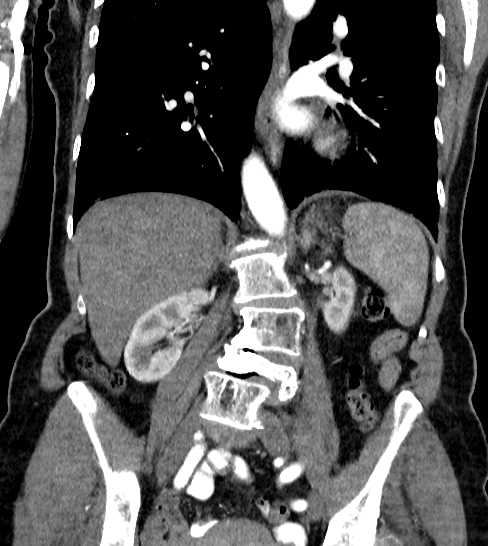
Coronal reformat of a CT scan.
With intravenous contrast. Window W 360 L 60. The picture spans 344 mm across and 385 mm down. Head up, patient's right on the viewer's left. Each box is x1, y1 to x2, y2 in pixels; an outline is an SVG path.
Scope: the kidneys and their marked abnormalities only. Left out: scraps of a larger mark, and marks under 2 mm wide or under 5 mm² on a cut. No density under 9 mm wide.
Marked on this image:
Right kidney tissue: outline M199 290H205L209 294V297L207 301L198 308L197 313L194 311L191 313L193 316V327L176 336L177 339L183 341V346L175 366L167 374L153 381H141L130 374L125 365V347L132 333L133 327L139 321V319L151 309L172 297Z. Left kidney tissue: outline M340 267L345 268L353 278L354 297L348 323L342 330H337L332 328L327 323L323 311L325 302L329 301L335 295V291L333 288V274L334 271Z.
No focal abnormality is marked in either kidney on this image.